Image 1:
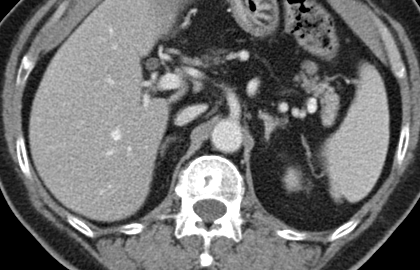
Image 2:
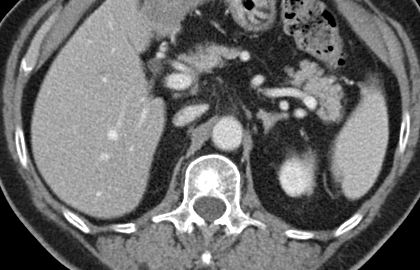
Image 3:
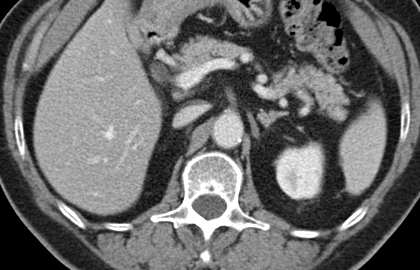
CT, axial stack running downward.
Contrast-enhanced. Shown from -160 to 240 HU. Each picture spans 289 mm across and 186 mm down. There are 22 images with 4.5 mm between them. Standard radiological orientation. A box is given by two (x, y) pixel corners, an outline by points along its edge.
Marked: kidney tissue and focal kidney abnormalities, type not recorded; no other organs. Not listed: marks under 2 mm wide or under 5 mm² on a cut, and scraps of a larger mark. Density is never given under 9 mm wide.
Left kidney: first seen on image 1. On image 3, left kidney (274, 141)-(326, 201).
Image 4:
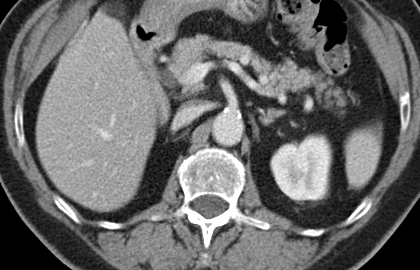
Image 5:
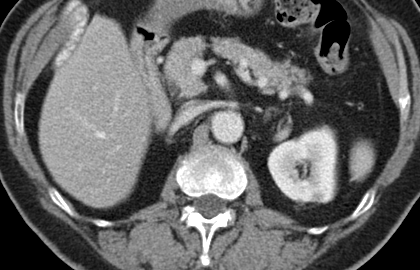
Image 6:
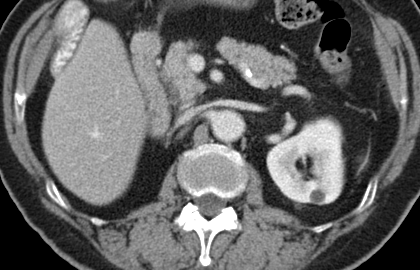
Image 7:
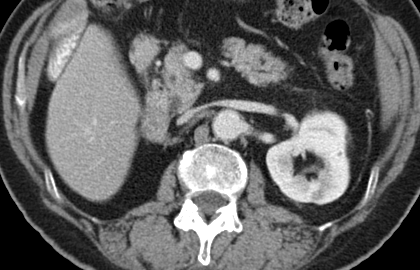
Image 5: left kidney (266, 125)-(339, 204). 12 x 10 mm focal lesion of the left kidney, posterior upper pole, on images 5 to 7, widest on image 6 at (309, 187)-(326, 204); mean about 0 HU, near water density, hypodense to the adjacent parenchyma (165 HU). Focal lesion of the left kidney, seen on image 7, (337, 151)-(343, 157); smaller than 5 mm in this plane.
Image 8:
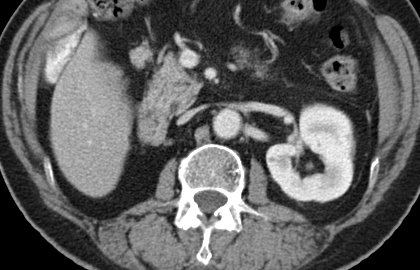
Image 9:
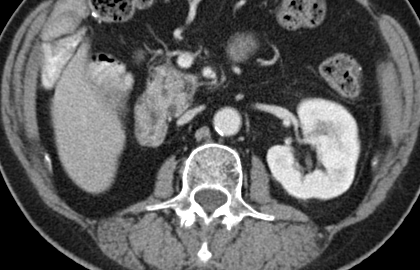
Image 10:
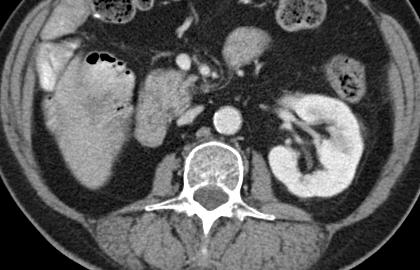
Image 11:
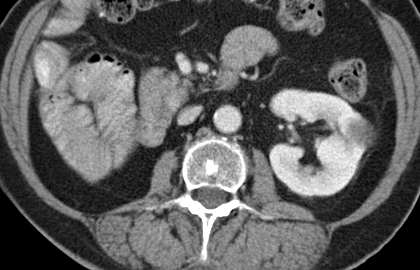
Image 10: left kidney (267, 92)-(367, 199). Focal lesion of the left kidney, seen on image 8, (269, 156)-(276, 162); under 5 mm on this cut. Another focal lesion on the left continues beyond image 11.
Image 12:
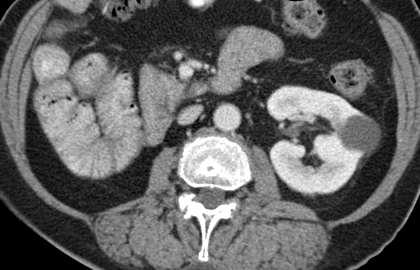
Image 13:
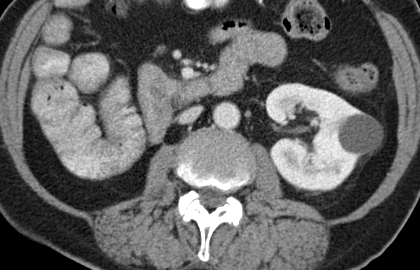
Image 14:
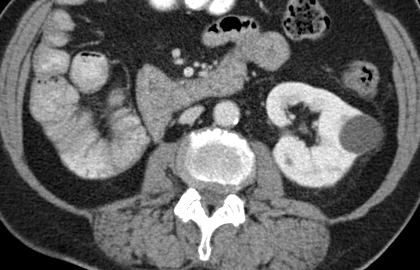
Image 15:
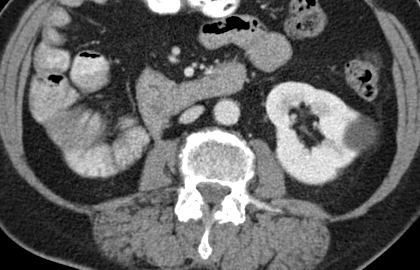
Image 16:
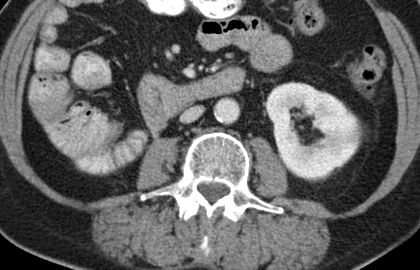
Image 15: left kidney outline (286, 82) (303, 82) (317, 89) (329, 92) (337, 96) (359, 116) (348, 124) (343, 136) (343, 143) (347, 148) (355, 151) (357, 155) (346, 167) (329, 181) (320, 183) (307, 183) (300, 181) (290, 175) (279, 161) (276, 153) (276, 128) (269, 114) (266, 111) (266, 100) (271, 92) (277, 86). Focal lesion of the left kidney, posteromedial interpolar region, 6 x 5 mm, on image 14 at (284, 157)-(294, 166). The left kidney has a focal lesion of 32 x 30 mm, lateral part, at the junction of the lower pole and interpolar region, on images 10 to 16, widest on image 13 at (337, 111)-(385, 157); mean about 5 HU, near water density.
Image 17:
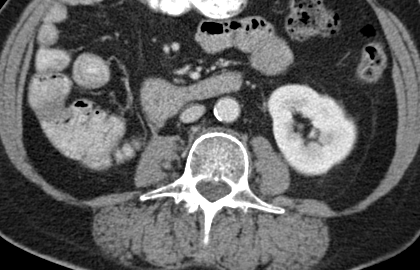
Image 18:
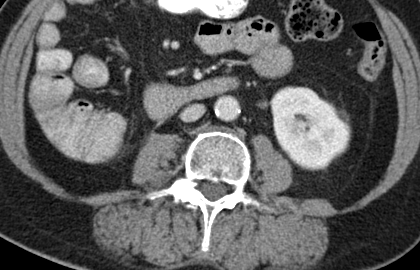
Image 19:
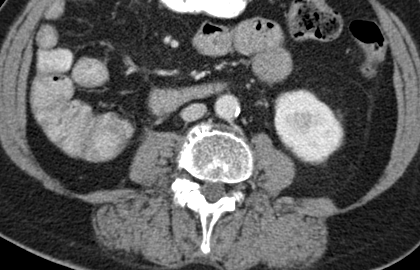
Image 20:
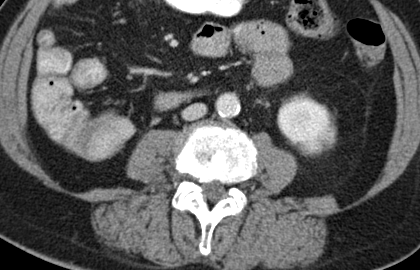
On image 20, left kidney (276, 94)-(337, 154).
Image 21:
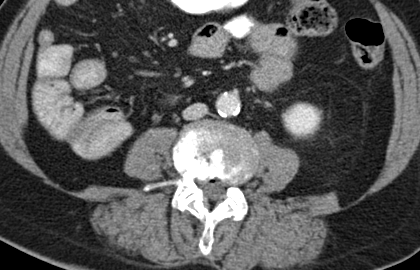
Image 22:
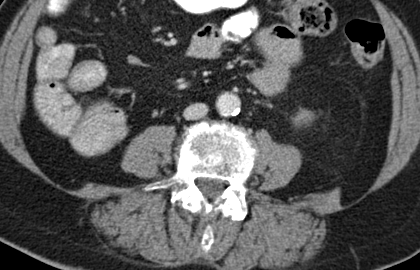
Image 22: left kidney (294, 110)-(313, 126). Images 21 to 22: no focal lesion recorded. Left kidney: last seen on image 22.
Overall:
The right renal fossa holds no kidney.
Left kidney: about 10.5 cm long, about 180 mL of kidney tissue, five marked focal lesions seen on these images.